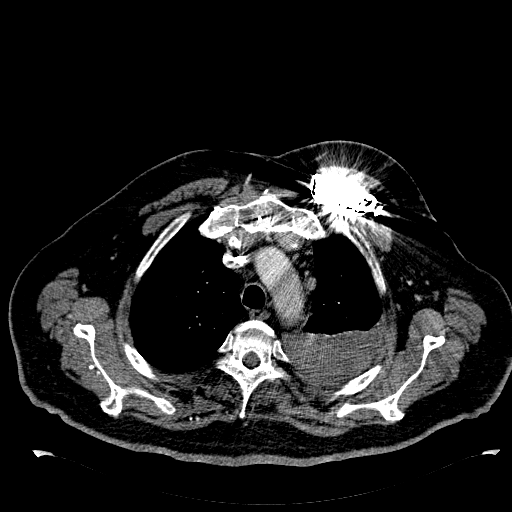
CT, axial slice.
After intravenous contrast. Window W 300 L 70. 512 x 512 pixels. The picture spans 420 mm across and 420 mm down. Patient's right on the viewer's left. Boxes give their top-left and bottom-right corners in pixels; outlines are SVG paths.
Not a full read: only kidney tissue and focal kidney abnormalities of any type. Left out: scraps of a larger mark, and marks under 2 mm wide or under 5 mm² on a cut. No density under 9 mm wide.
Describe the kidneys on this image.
No kidney is on this slice, which lies roughly 22 cm above the level of the kidneys.